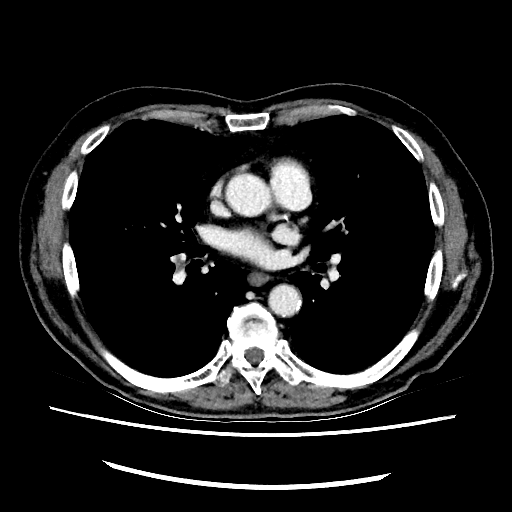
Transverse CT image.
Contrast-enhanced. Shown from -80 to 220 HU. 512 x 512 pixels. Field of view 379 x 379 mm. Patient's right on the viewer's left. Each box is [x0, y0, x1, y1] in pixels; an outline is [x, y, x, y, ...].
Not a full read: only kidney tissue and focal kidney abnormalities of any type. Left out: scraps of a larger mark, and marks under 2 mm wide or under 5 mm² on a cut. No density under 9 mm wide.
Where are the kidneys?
No kidney is on this slice, which lies roughly 14 cm above the level of the kidneys.
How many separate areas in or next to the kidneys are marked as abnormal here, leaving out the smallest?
None.